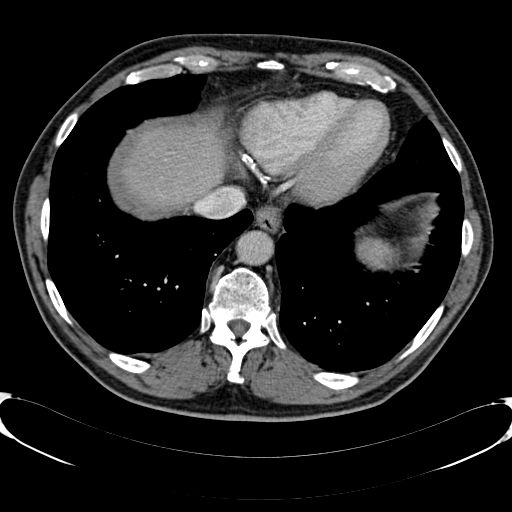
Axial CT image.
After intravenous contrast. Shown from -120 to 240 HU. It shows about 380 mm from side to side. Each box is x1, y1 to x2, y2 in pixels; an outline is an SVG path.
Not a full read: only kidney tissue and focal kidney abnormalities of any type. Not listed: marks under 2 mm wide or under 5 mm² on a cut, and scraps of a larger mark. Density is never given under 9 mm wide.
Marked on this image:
This slice is about 5 cm above the level of the kidneys and shows no kidney.